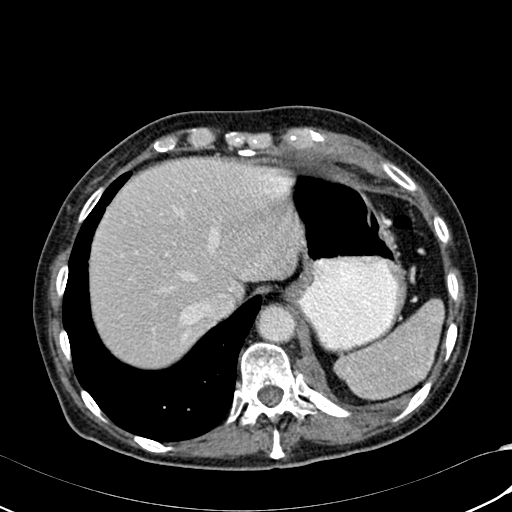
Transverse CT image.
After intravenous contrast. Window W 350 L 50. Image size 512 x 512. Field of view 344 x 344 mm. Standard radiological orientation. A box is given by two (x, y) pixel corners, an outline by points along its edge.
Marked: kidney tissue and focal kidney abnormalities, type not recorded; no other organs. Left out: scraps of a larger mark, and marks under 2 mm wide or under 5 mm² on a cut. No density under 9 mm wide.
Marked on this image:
This slice is roughly 3 cm above the level of the kidneys and shows no kidney.